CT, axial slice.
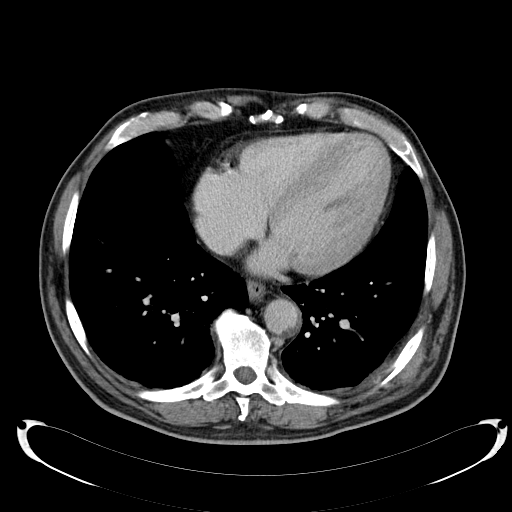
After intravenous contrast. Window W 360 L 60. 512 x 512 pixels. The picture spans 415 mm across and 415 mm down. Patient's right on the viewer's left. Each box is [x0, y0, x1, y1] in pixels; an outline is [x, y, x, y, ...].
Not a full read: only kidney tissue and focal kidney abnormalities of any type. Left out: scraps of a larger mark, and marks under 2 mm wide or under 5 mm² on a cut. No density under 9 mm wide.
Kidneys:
This slice is roughly 11 cm above the level of the kidneys and shows no kidney.